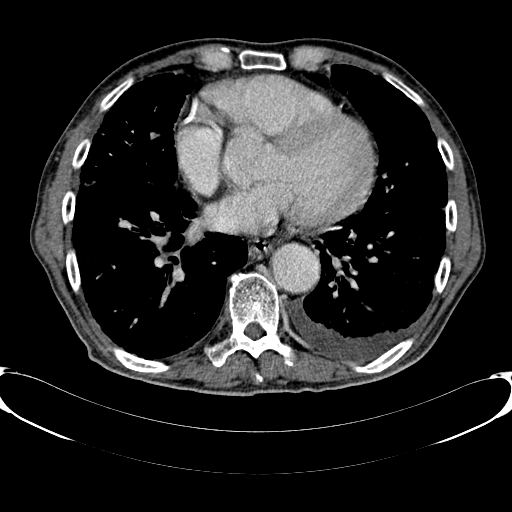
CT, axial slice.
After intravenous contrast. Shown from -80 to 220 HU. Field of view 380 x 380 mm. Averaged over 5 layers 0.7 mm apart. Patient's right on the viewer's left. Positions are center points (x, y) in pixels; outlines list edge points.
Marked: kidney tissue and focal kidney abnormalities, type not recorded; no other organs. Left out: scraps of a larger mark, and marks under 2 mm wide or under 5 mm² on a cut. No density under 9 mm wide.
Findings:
This slice is about 8 cm above the level of the kidneys and shows no kidney.